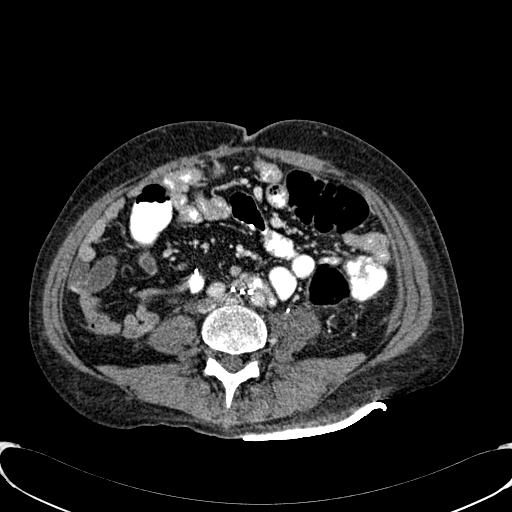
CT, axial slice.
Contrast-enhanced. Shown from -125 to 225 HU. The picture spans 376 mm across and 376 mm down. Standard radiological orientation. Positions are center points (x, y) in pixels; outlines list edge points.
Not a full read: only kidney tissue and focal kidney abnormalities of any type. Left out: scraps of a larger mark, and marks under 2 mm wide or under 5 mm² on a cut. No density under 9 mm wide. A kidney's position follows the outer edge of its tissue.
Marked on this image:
No kidney is on this slice, which lies less than 3 cm below the level of the kidneys.